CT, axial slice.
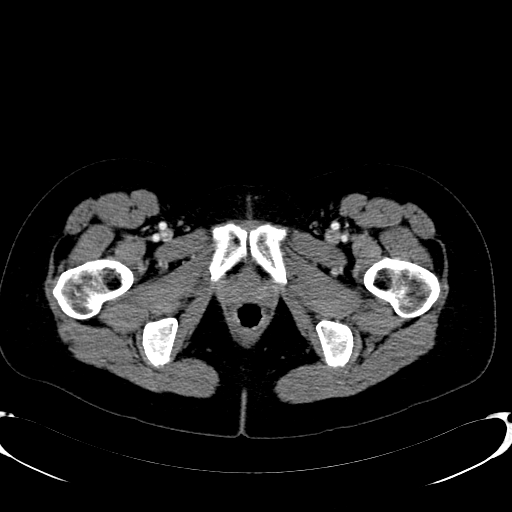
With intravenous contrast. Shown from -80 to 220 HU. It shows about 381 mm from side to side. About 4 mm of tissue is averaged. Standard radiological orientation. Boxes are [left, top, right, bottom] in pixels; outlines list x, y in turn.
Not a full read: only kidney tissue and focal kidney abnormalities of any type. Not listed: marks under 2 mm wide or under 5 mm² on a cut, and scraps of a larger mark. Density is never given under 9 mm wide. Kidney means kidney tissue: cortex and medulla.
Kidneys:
No kidney is on this slice, which lies roughly 21 cm below the level of the kidneys.